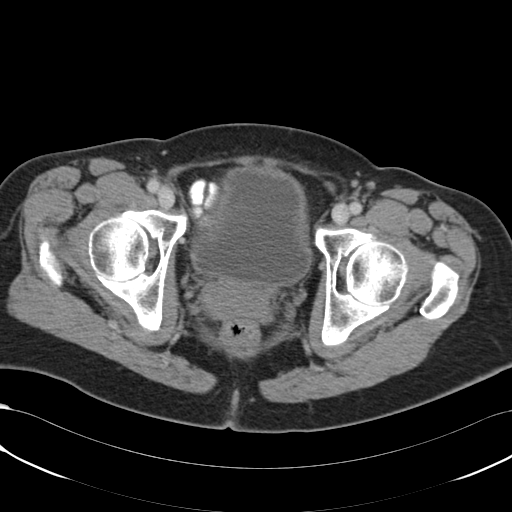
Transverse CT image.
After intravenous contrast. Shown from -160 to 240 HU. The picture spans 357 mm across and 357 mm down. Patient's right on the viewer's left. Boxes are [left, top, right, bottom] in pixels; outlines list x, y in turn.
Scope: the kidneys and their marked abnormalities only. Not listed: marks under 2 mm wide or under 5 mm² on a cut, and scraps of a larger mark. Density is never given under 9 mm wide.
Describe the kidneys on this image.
No kidney is on this slice, which lies about 13 cm below the level of the kidneys.